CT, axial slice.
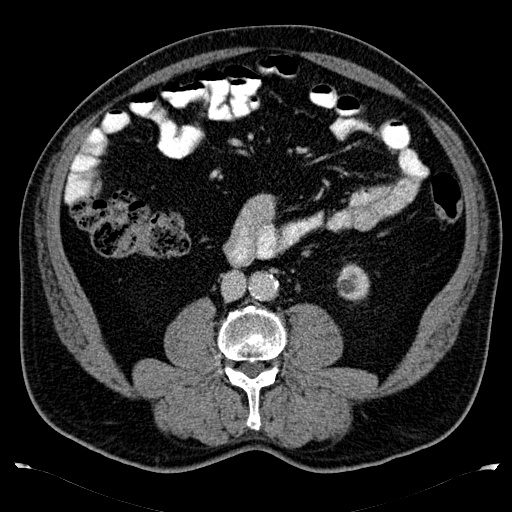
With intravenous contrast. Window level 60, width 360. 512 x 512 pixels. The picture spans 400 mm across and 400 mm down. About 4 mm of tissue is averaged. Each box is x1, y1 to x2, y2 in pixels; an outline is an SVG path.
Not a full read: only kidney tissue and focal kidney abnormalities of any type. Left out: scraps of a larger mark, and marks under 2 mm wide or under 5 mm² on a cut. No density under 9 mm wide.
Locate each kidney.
The right kidney is not seen on this cut. Left kidney tissue: outline M349 264L356 265L359 268L364 270L367 277L369 278L370 283L369 293L367 294V296L365 298H363L360 301L347 300L345 297H343L340 294L342 292L344 294L348 295L353 292L356 288V285L354 280L357 278V276L354 274H353L350 277L351 279L350 280L343 279L338 282L340 271Z, cut through its lower pole.
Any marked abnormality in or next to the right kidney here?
None to list on this cut.
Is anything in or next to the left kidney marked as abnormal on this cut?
Yes. The left kidney has a focal lesion of 18 mm, at x1=338 y1=273 x2=358 y2=296; mean about 10 HU, near water density, lower than the kidney tissue beside it (about 110 HU).